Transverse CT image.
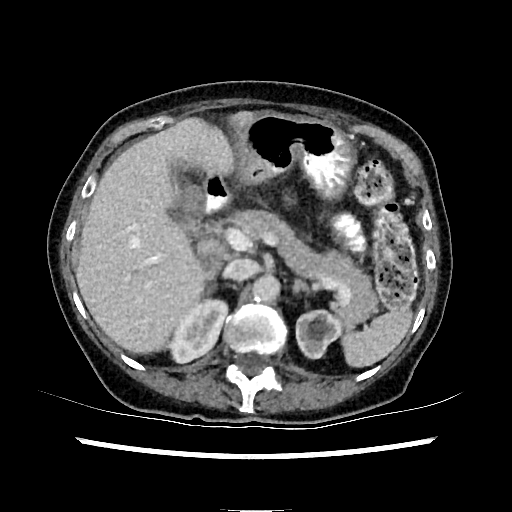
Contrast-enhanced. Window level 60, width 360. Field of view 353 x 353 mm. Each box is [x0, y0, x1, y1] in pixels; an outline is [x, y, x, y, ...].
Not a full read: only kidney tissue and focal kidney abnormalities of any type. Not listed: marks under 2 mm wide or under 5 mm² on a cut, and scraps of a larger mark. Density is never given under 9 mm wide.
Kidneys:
Right kidney tissue: outline [206, 299, 219, 299, 227, 304, 228, 315, 223, 323, 221, 329, 222, 332, 215, 346, 207, 354, 195, 358, 188, 363, 177, 364, 178, 362, 173, 357, 173, 336, 176, 327, 181, 318, 186, 313, 190, 311, 198, 303], at the level of its upper pole. Left kidney tissue: outline [313, 310, 327, 310, 325, 311, 328, 312, 331, 316, 333, 316, 342, 327, 338, 337, 327, 346, 324, 353, 320, 356, 319, 359, 310, 359, 308, 356, 301, 352, 296, 339, 296, 321, 299, 317, 311, 313, 314, 311]; the slice crosses its upper pole.
No focal abnormality is marked in either kidney on this image.